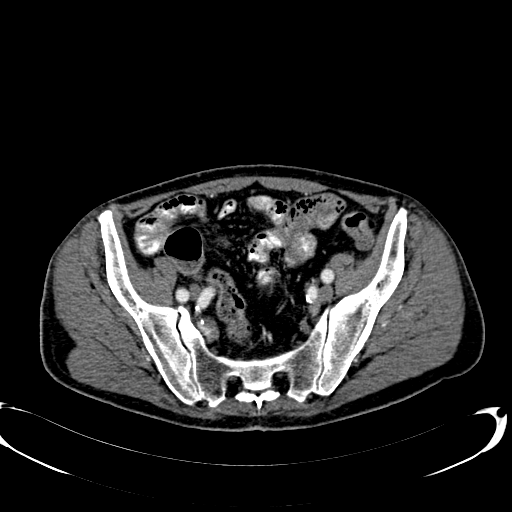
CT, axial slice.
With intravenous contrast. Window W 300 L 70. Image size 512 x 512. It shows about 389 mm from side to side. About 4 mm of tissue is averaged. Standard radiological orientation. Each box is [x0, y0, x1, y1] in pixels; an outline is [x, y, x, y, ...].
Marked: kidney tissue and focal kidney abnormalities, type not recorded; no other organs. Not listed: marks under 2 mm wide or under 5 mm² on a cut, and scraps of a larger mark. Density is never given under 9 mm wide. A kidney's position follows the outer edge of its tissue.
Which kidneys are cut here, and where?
No kidney is on this slice, which lies roughly 10 cm below the level of the kidney.
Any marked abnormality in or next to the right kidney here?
No.
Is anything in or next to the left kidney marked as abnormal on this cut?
No.